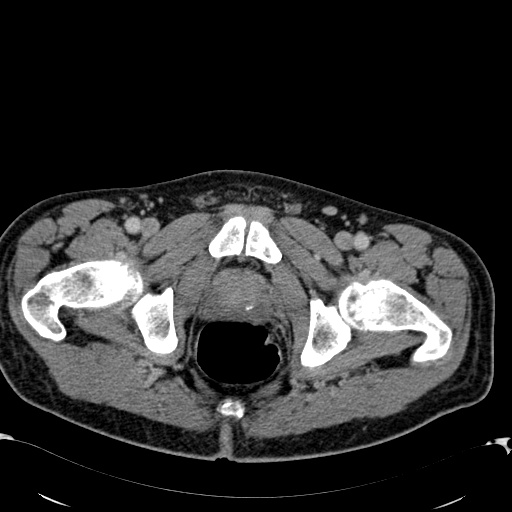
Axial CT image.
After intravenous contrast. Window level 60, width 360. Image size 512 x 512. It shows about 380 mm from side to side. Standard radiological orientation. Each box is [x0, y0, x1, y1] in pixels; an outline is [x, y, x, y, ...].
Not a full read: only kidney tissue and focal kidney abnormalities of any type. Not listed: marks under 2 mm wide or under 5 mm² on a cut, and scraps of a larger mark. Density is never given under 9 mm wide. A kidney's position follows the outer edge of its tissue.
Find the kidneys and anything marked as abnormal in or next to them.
This slice is roughly 12 cm below the level of the kidneys and shows no kidney.